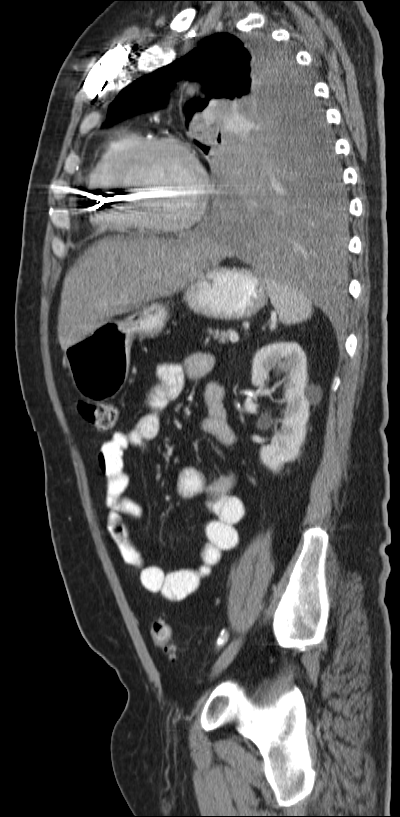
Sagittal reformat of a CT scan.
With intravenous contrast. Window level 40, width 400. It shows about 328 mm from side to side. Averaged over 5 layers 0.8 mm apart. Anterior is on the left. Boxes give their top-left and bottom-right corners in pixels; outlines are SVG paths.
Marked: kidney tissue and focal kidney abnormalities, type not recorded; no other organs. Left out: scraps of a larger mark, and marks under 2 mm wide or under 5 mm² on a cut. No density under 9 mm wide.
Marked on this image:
Left kidney tissue: outline M275 342H296L306 355L308 385L305 387L303 395L312 405L309 407L306 435L298 456L295 460L285 464L279 471H271L262 463L260 452L261 447L263 445L266 446L269 444L272 441L275 433L281 428L283 412L286 407L284 401V390L287 379V374L284 371H279L277 369L273 370L269 373L268 382L261 388H257L252 383V366L254 357L258 351L263 347Z.
Abnormality of the left kidney, posterior part, 19 by 16 mm, at x1=302 y1=383 x2=324 y2=407.